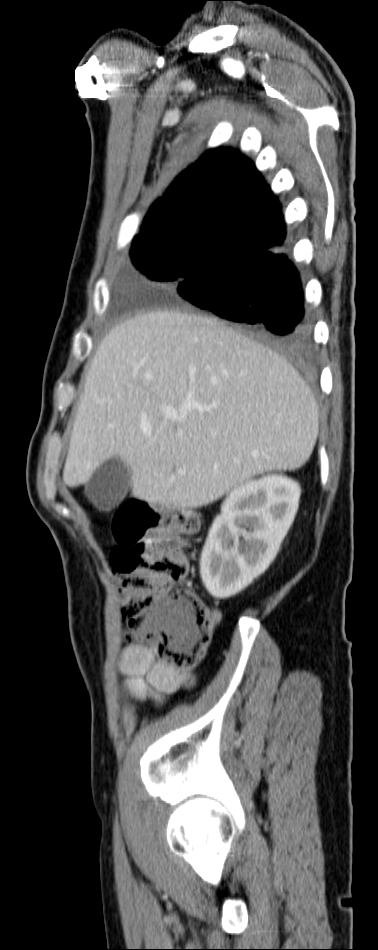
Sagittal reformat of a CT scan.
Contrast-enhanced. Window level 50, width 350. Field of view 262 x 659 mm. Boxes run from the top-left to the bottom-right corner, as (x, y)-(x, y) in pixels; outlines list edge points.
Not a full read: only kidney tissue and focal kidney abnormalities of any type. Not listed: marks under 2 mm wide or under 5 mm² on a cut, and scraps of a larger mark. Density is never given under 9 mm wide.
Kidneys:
Right kidney tissue: (198, 472)-(302, 600).
No focal abnormality is marked in the right kidney on this image.